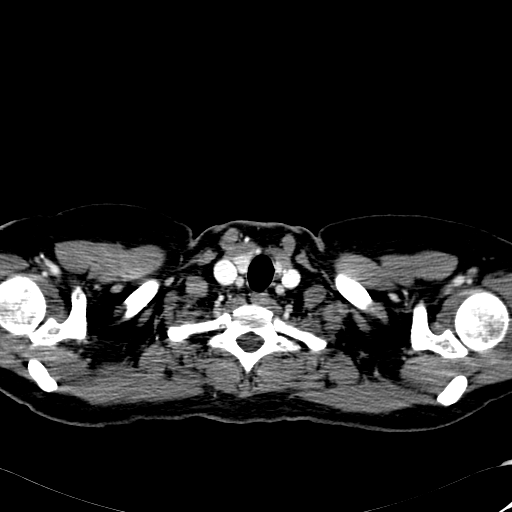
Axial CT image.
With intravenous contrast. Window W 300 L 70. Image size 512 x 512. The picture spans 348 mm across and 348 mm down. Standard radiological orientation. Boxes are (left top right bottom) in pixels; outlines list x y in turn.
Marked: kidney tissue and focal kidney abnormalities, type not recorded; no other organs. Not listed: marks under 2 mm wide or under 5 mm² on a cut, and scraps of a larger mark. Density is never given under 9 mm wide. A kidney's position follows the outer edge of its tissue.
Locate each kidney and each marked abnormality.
No kidney is on this slice, which lies about 26 cm above the level of the kidneys.